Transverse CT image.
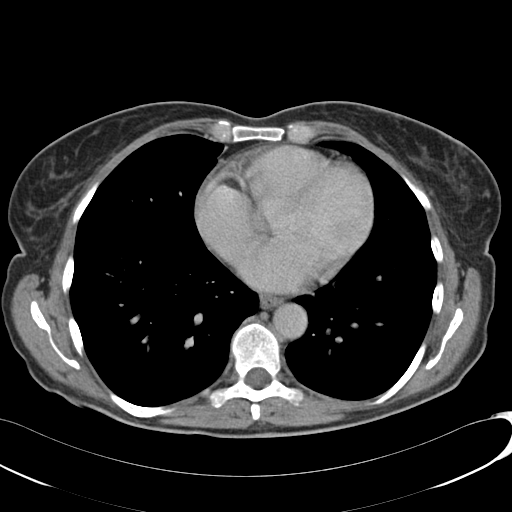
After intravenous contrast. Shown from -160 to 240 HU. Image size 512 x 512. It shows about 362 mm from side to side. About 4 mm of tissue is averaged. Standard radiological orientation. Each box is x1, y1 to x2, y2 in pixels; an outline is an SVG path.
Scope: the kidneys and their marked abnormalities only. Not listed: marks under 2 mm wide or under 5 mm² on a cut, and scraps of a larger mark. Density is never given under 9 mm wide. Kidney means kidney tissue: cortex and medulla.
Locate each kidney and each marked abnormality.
The slice lies above the level of the kidneys, by roughly 6 cm; no kidney tissue is cut.